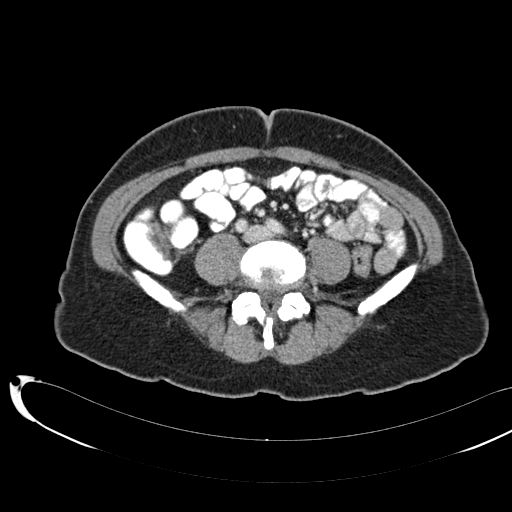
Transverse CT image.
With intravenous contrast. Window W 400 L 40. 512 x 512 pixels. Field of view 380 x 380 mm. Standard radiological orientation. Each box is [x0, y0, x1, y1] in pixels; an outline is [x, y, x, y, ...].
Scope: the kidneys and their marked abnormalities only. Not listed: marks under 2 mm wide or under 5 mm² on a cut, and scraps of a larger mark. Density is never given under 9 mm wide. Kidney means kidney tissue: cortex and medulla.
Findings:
The slice lies below the level of the kidneys, by less than 3 cm; no kidney tissue is cut.